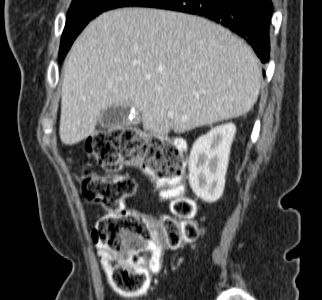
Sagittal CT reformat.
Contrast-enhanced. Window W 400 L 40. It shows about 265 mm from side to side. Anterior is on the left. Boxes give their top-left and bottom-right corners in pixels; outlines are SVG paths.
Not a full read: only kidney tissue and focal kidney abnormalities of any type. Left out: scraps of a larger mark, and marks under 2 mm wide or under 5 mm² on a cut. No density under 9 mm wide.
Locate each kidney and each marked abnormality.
Right kidney tissue: outline M225 124H232L235 130L231 151L228 156L227 175L225 185L223 187L224 189L222 192V196L215 202H204L194 193L192 189L191 182L189 180L188 160L191 155L195 141L199 137L203 136L205 133H207L216 126H223Z.
The right kidney shows no marked focal lesion here.